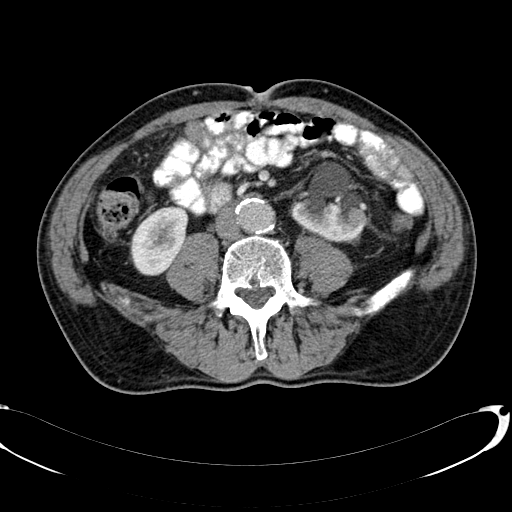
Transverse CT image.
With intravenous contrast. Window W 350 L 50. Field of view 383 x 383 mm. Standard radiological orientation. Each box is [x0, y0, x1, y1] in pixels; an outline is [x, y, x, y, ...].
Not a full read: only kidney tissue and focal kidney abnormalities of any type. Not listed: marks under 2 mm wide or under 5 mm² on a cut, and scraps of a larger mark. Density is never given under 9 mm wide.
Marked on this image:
Right kidney tissue: outline [167, 207, 179, 208, 187, 214, 188, 223, 186, 237, 184, 238, 182, 249, 176, 256, 174, 262, 162, 274, 142, 274, 136, 269, 135, 264, 132, 261, 132, 238, 134, 237, 138, 227, 151, 214, 153, 214, 155, 211], cut through its lower third. Left kidney tissue: outline [298, 204, 305, 204, 309, 207, 316, 209, 320, 209, 329, 206, 340, 207, 342, 208, 342, 211, 352, 211, 354, 209, 358, 209, 364, 212, 366, 225, 365, 228, 352, 241, 331, 242, 316, 235, 308, 229, 301, 226, 294, 220, 294, 208], at the level of its middle third.
7 x 5 mm lesion of the right kidney, medial part, at [167, 237, 176, 249].
No focal abnormality is marked in the left kidney on this image.